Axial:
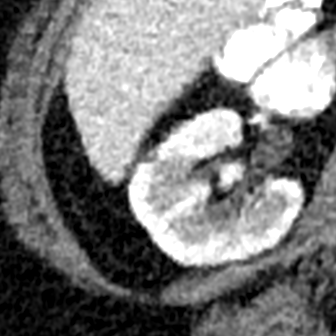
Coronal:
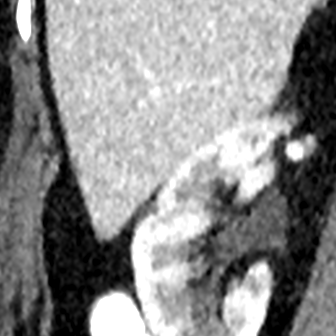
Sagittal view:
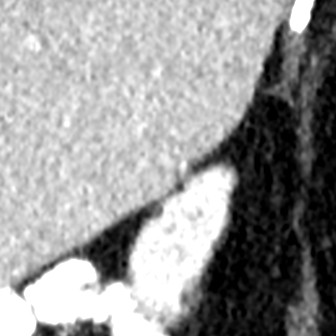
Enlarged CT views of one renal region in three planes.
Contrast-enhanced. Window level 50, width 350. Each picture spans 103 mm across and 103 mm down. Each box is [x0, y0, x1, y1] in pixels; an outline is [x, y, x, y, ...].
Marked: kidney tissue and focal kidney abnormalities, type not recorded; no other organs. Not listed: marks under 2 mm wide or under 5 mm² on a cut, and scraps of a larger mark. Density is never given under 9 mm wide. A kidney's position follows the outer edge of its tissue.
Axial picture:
Right kidney [125, 105, 308, 269]; the slice crosses its mid portion.
| Finding | Site and notes | Size | Density | Location |
|---|---|---|---|---|
| focal lesion, right kidney | smaller than 5 mm in this plane | - | - | [139, 149, 158, 165] |
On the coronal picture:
Right kidney [127, 111, 296, 335] (cut off by the picture's edge).
| Finding | Site and notes | Size | Density | Location |
|---|---|---|---|---|
| focal lesion, right kidney | lateral mid portion | 6 x 3 mm | - | [138, 203, 159, 220] |
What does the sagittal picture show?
Right kidney tissue: [125, 162, 236, 323].
| Finding | Site and notes | Size | Density | Location |
|---|---|---|---|---|
| focal lesion, right kidney | smaller than 5 mm in this plane | - | - | [150, 204, 165, 219] |
| focal lesion, right kidney | posterior lower pole | 9 x 6 mm | - | [177, 286, 207, 313] |
Axial [139, 149, 158, 165], coronal [138, 203, 159, 220] and sagittal [150, 204, 165, 219] show the same focal lesion: right kidney, anterolateral mid portion.